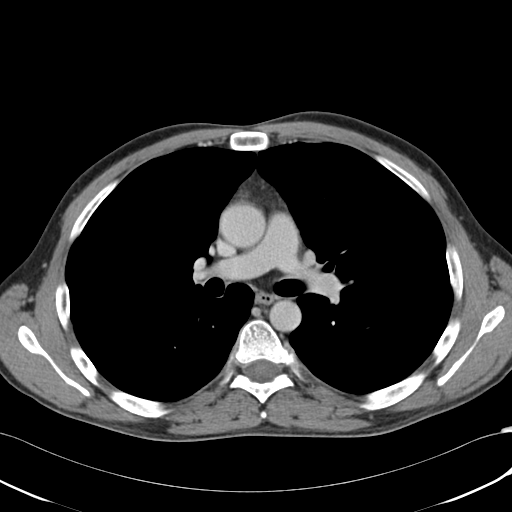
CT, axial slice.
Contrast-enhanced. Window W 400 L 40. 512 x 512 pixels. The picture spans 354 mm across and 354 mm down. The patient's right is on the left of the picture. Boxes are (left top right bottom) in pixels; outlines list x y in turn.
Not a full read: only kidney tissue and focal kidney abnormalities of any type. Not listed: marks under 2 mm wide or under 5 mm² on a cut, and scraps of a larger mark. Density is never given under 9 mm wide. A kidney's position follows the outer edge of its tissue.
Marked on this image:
No kidney is on this slice, which lies about 18 cm above the level of the kidneys.